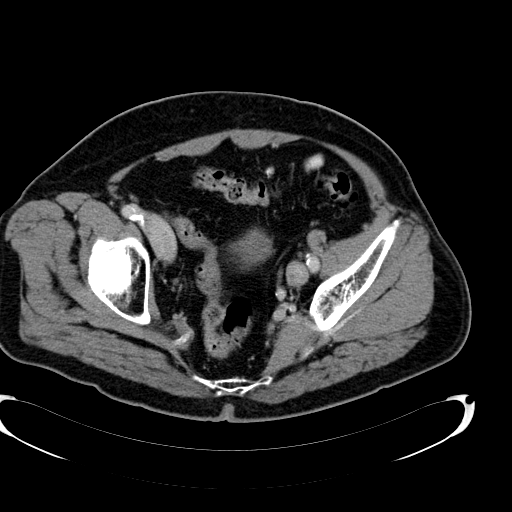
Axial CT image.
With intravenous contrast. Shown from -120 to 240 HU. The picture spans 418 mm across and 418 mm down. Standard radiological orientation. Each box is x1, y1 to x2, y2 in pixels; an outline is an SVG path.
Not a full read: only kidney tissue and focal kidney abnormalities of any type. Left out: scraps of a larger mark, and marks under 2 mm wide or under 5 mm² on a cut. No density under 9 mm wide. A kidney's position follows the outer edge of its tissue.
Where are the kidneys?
No kidney is on this slice, which lies about 11 cm below the level of the kidneys.
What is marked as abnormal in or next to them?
None.